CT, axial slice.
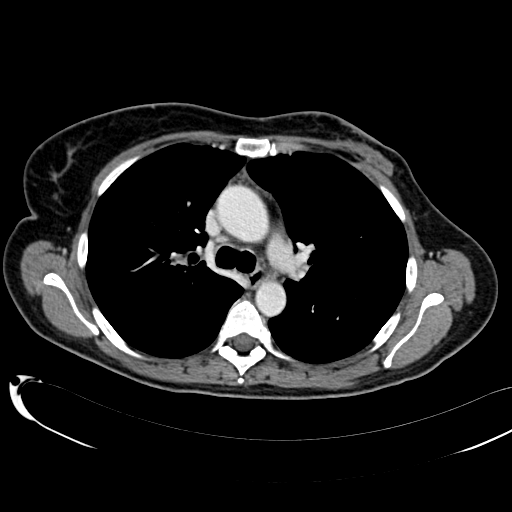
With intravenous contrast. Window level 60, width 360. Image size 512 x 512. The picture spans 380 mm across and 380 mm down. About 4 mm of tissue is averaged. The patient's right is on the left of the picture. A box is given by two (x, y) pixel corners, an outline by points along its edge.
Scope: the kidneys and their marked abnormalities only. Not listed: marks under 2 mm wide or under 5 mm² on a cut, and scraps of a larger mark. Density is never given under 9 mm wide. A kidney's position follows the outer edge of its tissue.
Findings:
No kidney is on this slice, which lies roughly 16 cm above the level of the kidneys.